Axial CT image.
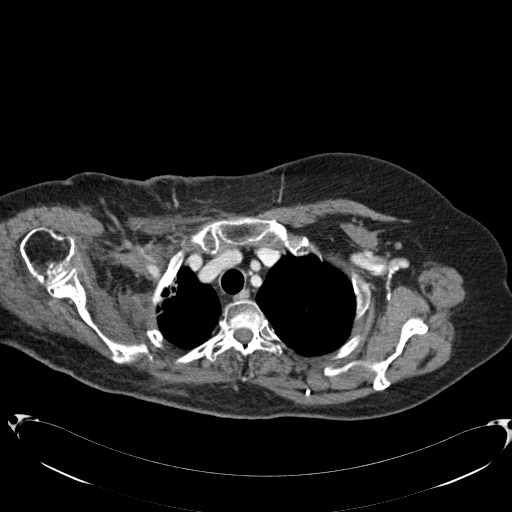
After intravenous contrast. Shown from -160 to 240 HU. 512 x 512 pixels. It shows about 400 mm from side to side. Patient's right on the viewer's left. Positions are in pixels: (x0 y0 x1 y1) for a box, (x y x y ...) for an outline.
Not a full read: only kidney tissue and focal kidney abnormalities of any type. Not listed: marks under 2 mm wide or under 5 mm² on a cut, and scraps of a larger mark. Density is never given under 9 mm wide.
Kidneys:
No kidney is on this slice, which lies about 22 cm above the level of the kidneys.